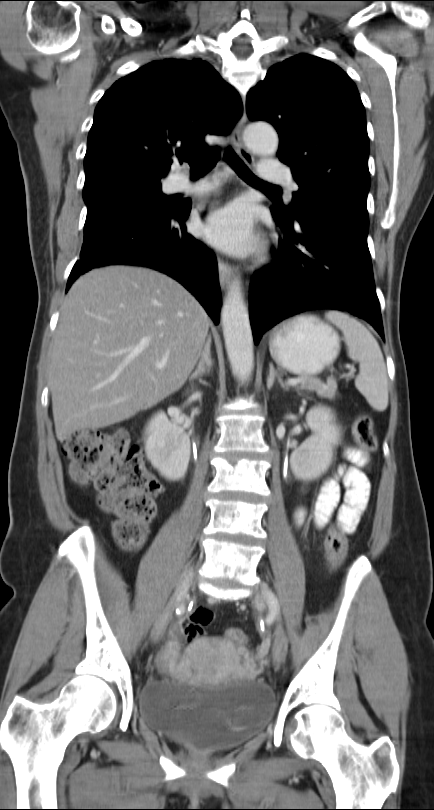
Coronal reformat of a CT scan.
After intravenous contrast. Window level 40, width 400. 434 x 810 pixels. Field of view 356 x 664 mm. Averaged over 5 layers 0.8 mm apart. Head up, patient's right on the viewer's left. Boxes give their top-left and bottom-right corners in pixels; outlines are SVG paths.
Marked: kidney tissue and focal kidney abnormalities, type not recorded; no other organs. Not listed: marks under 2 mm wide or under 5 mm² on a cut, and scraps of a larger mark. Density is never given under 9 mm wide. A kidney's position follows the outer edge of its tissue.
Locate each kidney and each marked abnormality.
Right kidney tissue: x1=143 y1=411 x2=192 y2=483. Left kidney tissue: x1=288 y1=404 x2=343 y2=482.
No focal lesion is recorded in either kidney on this cut.